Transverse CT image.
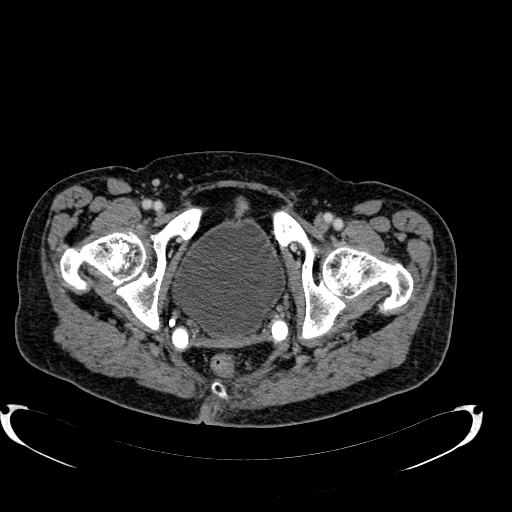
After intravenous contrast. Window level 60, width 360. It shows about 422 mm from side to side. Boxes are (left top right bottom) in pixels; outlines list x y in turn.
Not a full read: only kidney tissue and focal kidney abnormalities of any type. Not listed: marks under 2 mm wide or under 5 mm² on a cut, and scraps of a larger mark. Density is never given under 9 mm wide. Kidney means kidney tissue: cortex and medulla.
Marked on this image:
The slice lies below the level of the kidneys, by roughly 19 cm; no kidney tissue is cut.